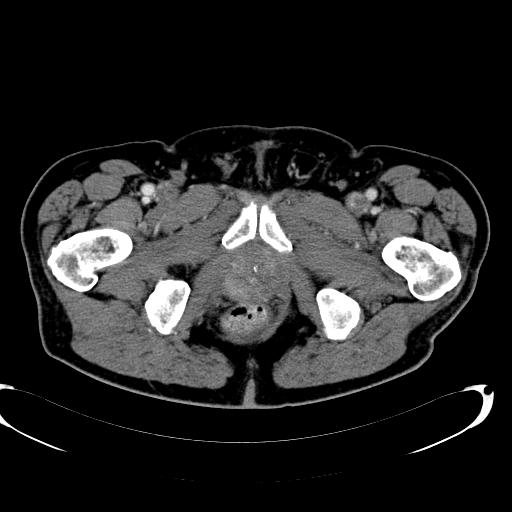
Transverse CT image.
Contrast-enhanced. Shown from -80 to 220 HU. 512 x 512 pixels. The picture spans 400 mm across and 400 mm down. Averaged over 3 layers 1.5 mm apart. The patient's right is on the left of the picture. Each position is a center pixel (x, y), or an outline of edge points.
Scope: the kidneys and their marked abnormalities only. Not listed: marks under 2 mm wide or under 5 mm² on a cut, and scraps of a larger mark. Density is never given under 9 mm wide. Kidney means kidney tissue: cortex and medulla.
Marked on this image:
This slice is roughly 20 cm below the level of the kidney and shows no kidney.